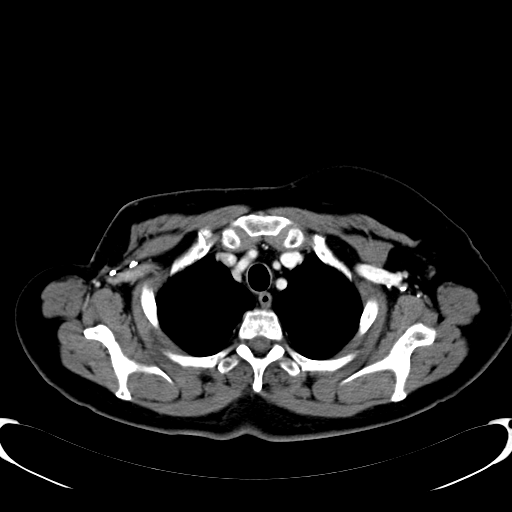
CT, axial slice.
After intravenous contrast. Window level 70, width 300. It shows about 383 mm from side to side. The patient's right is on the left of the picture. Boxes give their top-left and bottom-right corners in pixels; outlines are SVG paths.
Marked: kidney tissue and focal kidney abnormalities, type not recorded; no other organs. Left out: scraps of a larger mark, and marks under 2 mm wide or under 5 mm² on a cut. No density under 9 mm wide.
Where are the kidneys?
This slice is roughly 24 cm above the level of the kidneys and shows no kidney.
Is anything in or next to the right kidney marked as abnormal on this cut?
No.
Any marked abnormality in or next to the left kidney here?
No.